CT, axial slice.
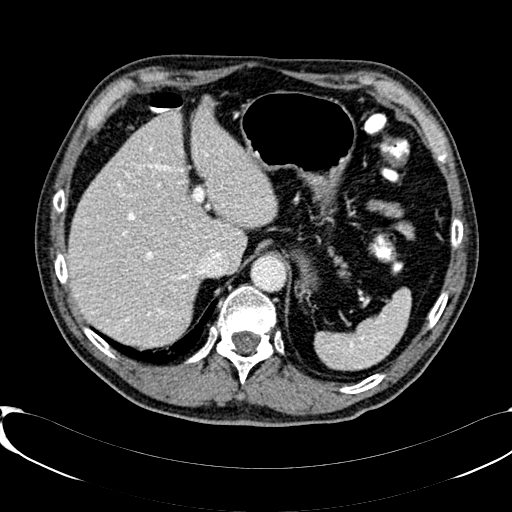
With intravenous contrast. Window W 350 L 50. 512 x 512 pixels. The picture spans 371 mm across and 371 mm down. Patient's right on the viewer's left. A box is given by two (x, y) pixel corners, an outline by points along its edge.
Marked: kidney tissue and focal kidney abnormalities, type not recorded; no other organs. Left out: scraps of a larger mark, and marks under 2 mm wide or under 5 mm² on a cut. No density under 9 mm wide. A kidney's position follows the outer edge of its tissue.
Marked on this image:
No kidney is on this slice, which lies roughly 3 cm above the level of the kidneys.